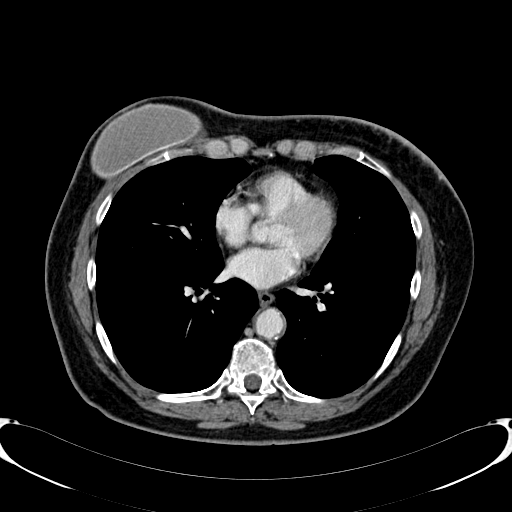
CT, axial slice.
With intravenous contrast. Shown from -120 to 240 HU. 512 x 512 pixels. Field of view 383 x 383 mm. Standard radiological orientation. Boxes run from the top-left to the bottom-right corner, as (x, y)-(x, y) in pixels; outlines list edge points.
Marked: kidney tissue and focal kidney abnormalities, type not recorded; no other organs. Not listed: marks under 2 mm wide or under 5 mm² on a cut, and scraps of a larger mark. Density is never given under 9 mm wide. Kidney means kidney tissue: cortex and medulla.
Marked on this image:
No kidney is on this slice, which lies roughly 11 cm above the level of the kidneys.